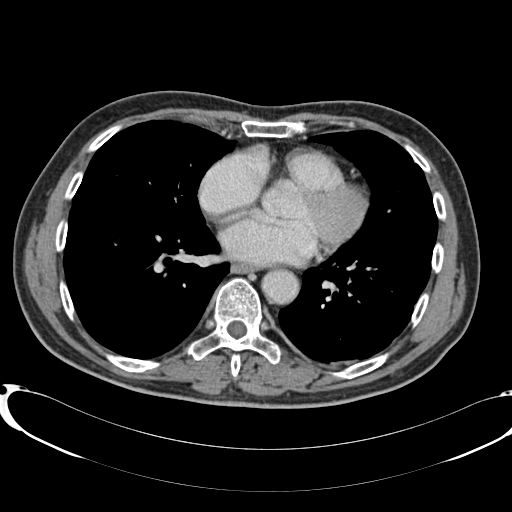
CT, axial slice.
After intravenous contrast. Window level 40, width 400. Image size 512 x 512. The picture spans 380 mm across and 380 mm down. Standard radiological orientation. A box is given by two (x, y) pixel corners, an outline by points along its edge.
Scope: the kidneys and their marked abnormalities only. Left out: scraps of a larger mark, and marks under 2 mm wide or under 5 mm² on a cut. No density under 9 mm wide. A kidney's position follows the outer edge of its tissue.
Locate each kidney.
No kidney is on this slice, which lies roughly 15 cm above the level of the kidney.
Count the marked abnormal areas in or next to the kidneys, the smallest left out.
None.